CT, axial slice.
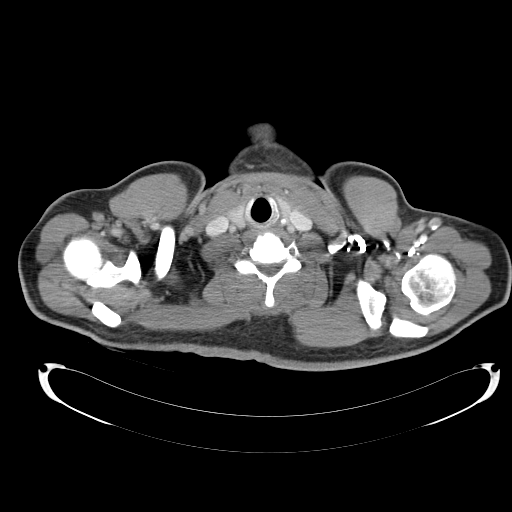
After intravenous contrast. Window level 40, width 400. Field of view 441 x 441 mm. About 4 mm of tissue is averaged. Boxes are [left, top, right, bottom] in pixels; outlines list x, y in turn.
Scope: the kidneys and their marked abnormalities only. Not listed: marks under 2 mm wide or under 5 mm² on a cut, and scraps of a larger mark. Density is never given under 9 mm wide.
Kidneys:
This slice is about 27 cm above the level of the kidneys and shows no kidney.